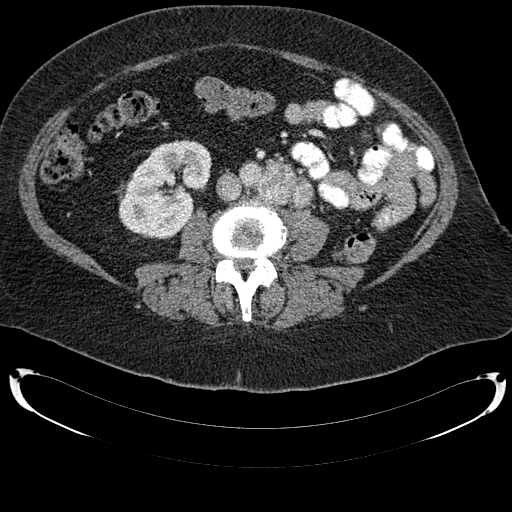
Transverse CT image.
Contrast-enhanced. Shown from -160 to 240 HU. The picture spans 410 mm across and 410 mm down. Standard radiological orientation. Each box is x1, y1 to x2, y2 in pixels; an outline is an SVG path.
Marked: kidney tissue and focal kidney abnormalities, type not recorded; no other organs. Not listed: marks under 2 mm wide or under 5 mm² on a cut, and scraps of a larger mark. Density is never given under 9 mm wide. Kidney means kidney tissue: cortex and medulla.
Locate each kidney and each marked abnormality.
Right kidney tissue: outline M174 141L198 142L207 150L211 161V169L207 181L202 186L203 187H187L189 186L185 184L183 181V175L186 168L184 165H177L175 167L171 175V186L168 177L162 181L157 187L158 193L164 196H167L168 191L170 194L171 191H184L192 200L193 213L191 217L172 236L169 237L140 234L129 231L124 226L119 216V209L122 202L125 199V192L130 180H132L133 175L138 167L150 158L155 148Z. There is no left kidney.
No focal abnormality is marked in the right kidney on this image.